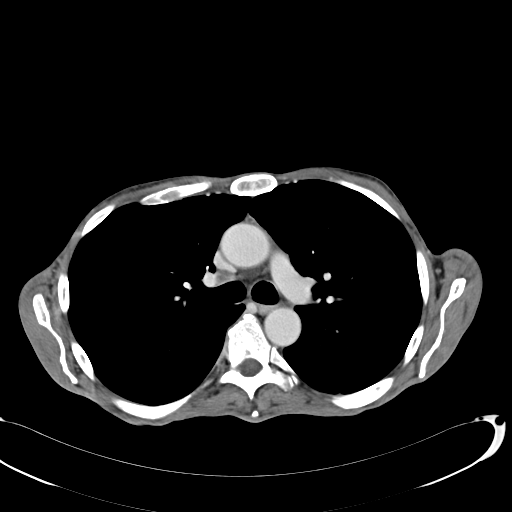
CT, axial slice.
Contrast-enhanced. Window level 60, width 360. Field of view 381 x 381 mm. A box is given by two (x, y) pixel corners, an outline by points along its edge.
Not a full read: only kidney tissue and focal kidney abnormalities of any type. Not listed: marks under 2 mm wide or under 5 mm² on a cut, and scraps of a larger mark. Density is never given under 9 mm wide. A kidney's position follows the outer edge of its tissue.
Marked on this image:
No kidney is on this slice, which lies roughly 22 cm above the level of the kidney.